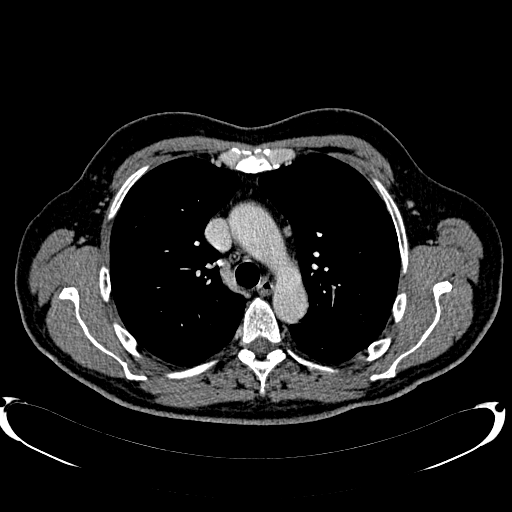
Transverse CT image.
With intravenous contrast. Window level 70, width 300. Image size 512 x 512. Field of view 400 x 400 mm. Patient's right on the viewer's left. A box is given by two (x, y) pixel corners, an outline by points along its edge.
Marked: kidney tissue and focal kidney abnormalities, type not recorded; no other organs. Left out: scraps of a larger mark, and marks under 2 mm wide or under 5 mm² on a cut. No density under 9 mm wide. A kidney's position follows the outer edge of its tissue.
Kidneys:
This slice is roughly 16 cm above the level of the kidneys and shows no kidney.